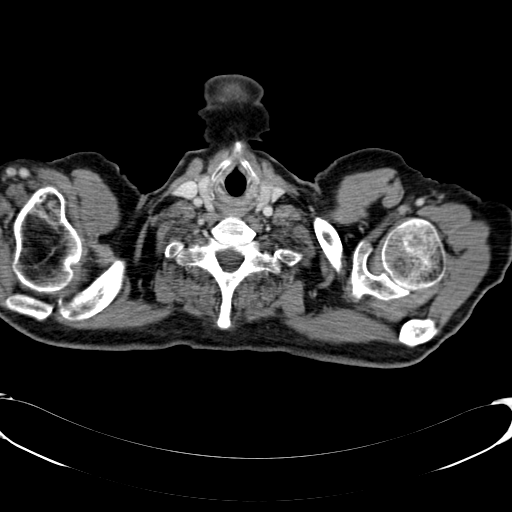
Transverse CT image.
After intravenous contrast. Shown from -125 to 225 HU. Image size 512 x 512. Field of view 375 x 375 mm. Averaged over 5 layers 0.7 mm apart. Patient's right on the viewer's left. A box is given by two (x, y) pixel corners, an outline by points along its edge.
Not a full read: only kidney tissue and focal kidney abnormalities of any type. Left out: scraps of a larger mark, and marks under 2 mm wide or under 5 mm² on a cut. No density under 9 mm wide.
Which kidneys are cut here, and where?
The slice lies above the level of the kidneys, by roughly 28 cm; no kidney tissue is cut.
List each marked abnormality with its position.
None.